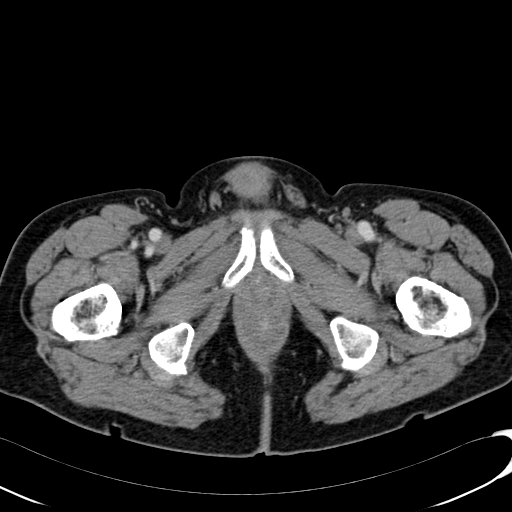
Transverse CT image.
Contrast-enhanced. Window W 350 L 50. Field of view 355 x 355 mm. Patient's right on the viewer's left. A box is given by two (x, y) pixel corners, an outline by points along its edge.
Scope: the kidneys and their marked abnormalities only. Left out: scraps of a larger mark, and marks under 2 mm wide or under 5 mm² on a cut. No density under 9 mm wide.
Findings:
The slice lies below the level of the kidneys, by roughly 21 cm; no kidney tissue is cut.